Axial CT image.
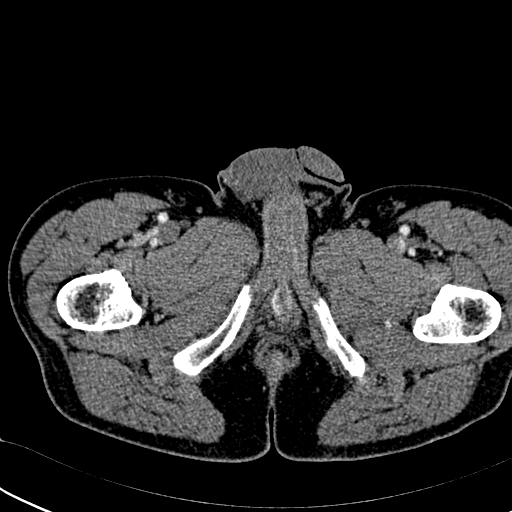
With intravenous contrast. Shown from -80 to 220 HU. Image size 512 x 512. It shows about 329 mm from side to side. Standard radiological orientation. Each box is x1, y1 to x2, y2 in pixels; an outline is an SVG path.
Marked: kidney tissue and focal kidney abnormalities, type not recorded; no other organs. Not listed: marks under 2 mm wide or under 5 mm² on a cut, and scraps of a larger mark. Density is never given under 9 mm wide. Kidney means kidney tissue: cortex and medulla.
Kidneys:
The slice lies below the level of the kidney, by about 24 cm; no kidney tissue is cut.